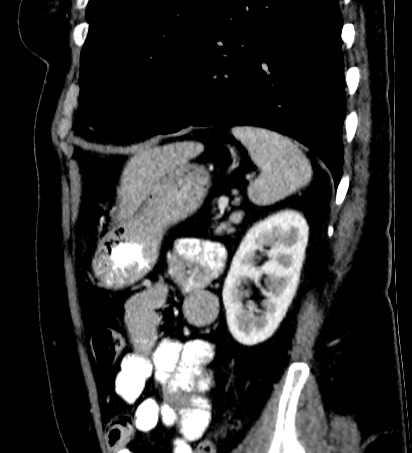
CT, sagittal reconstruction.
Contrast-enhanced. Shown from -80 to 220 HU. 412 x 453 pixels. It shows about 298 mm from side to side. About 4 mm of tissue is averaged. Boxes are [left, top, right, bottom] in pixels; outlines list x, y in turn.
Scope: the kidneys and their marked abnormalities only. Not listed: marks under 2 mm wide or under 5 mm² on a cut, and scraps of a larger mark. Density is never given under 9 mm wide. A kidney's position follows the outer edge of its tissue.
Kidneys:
Left kidney [221, 208, 310, 347].
The left kidney shows no marked focal lesion here.